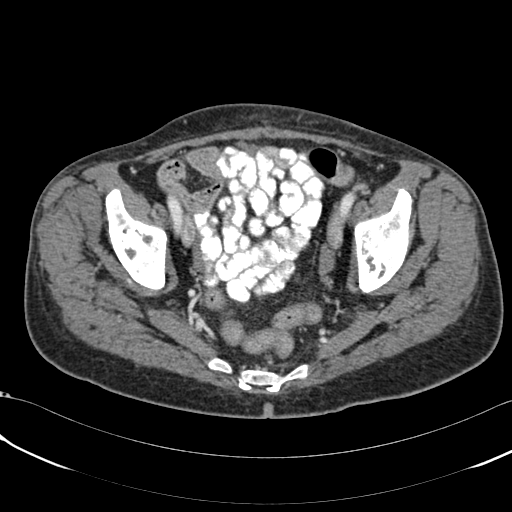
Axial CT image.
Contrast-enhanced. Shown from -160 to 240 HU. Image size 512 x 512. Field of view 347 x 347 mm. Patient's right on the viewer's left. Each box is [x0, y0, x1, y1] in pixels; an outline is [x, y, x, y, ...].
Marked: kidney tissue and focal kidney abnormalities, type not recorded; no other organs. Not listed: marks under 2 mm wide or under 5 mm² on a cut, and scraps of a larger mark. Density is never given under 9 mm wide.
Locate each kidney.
The slice lies below the level of the kidneys, by about 11 cm; no kidney tissue is cut.
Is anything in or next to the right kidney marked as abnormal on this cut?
No.
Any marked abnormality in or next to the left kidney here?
No.